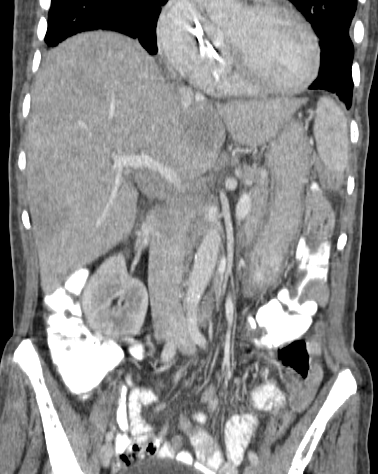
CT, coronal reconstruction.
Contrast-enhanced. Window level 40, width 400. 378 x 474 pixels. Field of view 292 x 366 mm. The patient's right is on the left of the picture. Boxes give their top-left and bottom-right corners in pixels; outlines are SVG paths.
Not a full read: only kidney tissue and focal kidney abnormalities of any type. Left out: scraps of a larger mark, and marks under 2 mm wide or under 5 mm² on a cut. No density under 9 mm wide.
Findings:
The right renal parenchyma is at x1=81 y1=251 x2=149 y2=340. No left kidney on this image.
No focal abnormality is marked in the right kidney on this image.